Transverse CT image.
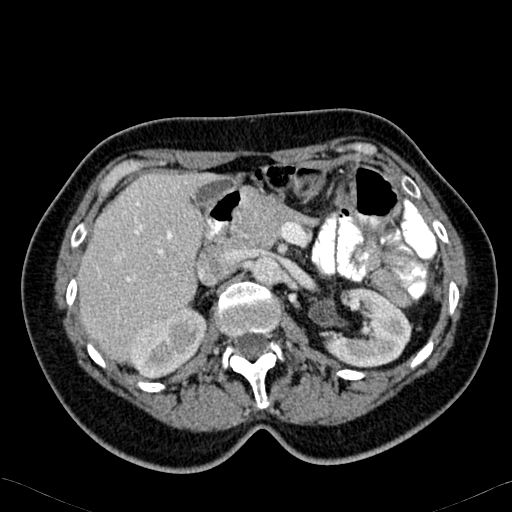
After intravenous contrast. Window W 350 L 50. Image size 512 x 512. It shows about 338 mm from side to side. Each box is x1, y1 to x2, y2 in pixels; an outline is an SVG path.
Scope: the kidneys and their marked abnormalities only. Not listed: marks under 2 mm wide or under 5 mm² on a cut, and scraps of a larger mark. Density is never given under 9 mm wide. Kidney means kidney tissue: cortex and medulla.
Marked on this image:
The right renal parenchyma is at x1=130 y1=307 x2=209 y2=381, at the level of its upper pole. The left renal parenchyma is at x1=324 y1=287 x2=413 y2=370, cut through its interpolar region.
No focal abnormality is marked in either kidney on this image.